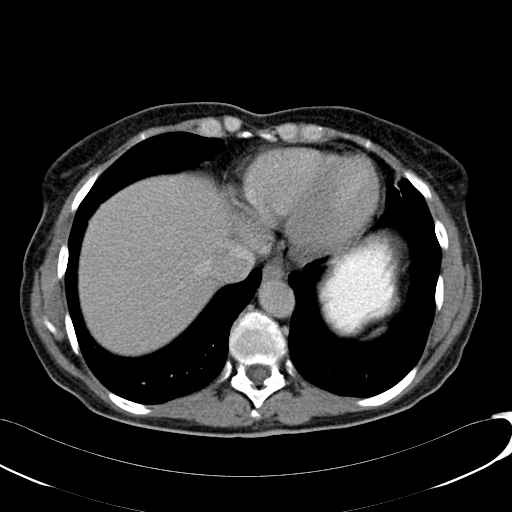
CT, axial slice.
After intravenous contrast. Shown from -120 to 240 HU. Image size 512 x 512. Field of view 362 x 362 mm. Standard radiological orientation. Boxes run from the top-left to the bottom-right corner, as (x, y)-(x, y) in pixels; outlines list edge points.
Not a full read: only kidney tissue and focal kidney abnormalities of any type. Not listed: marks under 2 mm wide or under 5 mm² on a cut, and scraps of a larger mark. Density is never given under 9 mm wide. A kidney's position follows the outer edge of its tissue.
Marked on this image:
The slice lies above the level of the kidneys, by roughly 3 cm; no kidney tissue is cut.